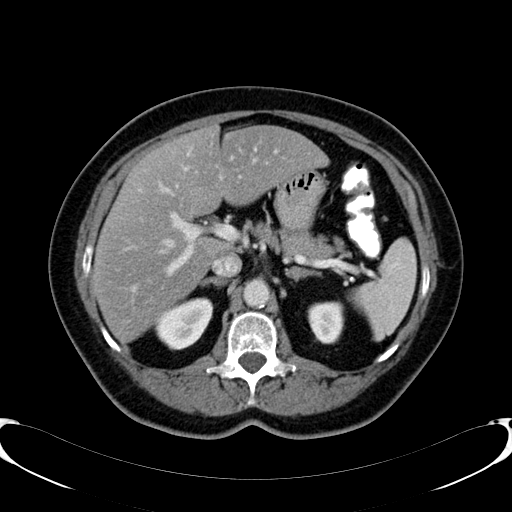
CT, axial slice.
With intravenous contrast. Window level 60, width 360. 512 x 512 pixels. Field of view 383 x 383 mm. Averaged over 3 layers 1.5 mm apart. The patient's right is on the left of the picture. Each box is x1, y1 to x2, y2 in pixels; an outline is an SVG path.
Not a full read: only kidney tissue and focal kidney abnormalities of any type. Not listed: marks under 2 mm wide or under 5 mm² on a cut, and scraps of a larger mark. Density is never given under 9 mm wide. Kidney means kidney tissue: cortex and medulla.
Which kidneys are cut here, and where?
Right kidney tissue: outline M199 298H207L213 306L212 318L207 325L205 331L196 343L181 350H170L168 346L165 343H163L157 335L156 326L159 317L173 307L186 301Z, cut through its upper pole. Left kidney tissue: outline M328 303H339L341 305L343 328L339 338L335 343L323 344L316 337L312 330L309 321V310L313 304Z, cut through its upper pole.
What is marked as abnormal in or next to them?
No focal abnormality is marked in either kidney on this image.